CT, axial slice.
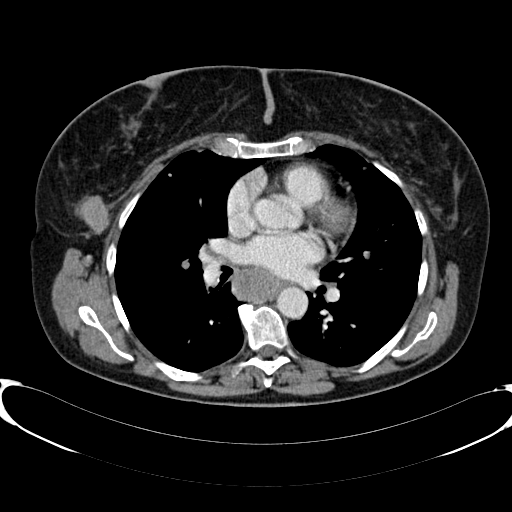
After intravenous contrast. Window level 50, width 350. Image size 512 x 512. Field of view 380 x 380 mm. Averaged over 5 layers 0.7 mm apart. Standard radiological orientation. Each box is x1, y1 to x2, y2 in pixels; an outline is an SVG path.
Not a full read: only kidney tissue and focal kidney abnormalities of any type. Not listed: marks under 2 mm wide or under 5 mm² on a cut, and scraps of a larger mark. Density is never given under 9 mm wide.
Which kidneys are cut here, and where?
This slice is roughly 10 cm above the level of the kidneys and shows no kidney.
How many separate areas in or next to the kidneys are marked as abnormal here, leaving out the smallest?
None.